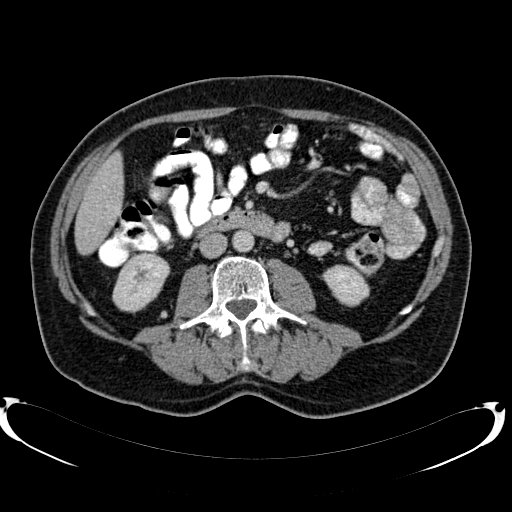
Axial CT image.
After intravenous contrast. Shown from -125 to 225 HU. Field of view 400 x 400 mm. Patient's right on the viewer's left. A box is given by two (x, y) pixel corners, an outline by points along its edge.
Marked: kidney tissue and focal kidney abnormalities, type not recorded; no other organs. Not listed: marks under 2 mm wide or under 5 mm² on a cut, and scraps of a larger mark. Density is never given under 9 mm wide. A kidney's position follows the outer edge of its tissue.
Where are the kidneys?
Right kidney tissue: outline (139, 255) (156, 255) (161, 257) (168, 264) (169, 274) (166, 277) (163, 287) (161, 288) (161, 291) (157, 295) (155, 300) (149, 303) (142, 310) (133, 312) (123, 310) (122, 308) (116, 305) (113, 295) (116, 280) (118, 279) (120, 271) (129, 262) (133, 260) (133, 256), at the level of its lower third. Left kidney tissue: outline (334, 266) (347, 266) (352, 268) (356, 270) (365, 279) (369, 287) (369, 294) (362, 302) (354, 306) (348, 306) (340, 302) (333, 295) (326, 284) (323, 275) (327, 270), at the level of its lower third.
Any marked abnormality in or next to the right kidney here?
No. No focal abnormality is recorded in the right kidney on this cut.
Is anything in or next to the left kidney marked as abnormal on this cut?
No. No focal abnormality is marked in the left kidney on this image.